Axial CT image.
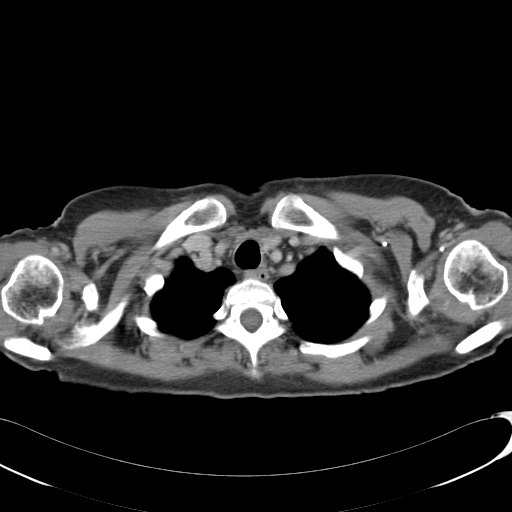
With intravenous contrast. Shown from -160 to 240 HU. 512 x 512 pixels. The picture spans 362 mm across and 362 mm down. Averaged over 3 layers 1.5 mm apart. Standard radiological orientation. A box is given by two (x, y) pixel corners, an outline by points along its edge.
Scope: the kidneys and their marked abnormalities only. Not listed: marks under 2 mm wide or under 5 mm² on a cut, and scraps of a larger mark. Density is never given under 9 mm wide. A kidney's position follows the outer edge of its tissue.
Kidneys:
No kidney is on this slice, which lies about 20 cm above the level of the kidneys.